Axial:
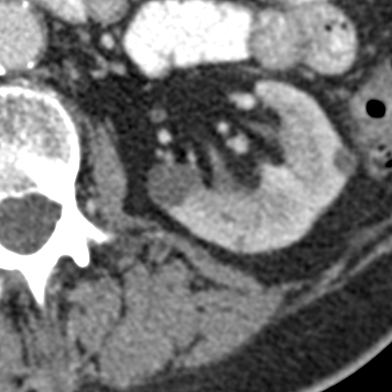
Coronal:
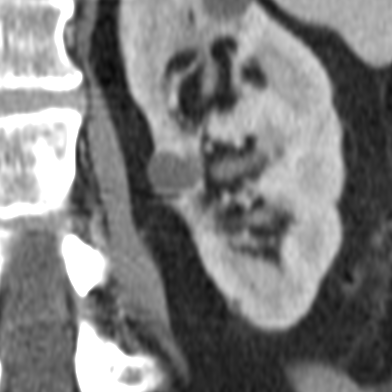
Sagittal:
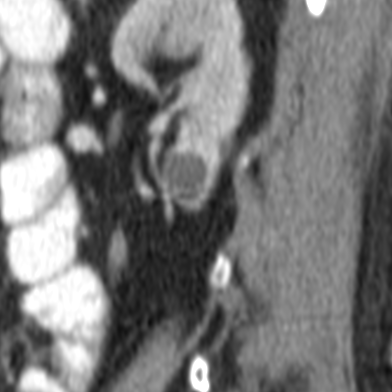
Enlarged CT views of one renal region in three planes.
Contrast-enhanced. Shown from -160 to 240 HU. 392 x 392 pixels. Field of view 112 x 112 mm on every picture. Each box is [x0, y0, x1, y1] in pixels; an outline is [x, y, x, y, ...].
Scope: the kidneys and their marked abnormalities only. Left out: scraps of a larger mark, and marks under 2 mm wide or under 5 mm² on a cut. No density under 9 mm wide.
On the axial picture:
Left kidney tissue: outline [266, 80, 284, 82, 287, 87, 298, 89, 301, 94, 309, 96, 324, 111, 327, 120, 331, 122, 332, 128, 338, 132, 341, 142, 341, 147, 336, 152, 334, 165, 347, 181, 343, 185, 343, 190, 339, 192, 338, 197, 313, 220, 310, 230, 296, 244, 277, 247, 272, 252, 245, 252, 242, 251, 244, 246, 243, 238, 241, 237, 237, 240, 237, 249, 234, 250, 231, 247, 212, 244, 210, 240, 205, 240, 198, 237, 196, 233, 191, 233, 168, 209, 179, 207, 191, 195, 203, 190, 205, 186, 210, 190, 250, 190, 261, 179, 261, 170, 269, 162, 280, 162, 282, 160, 280, 120, 270, 110, 262, 108, 258, 98, 254, 96, 254, 87, 259, 82], at the level of its mid portion.
Focal abnormality of the left kidney, medial part, 17 x 14 mm, at [146, 162, 206, 211]; attenuation near 10 HU, close to water in density.
Left renal focal abnormality, at [235, 235, 246, 253]; smaller than 5 mm in this plane.
10 x 8 mm focal abnormality of the left kidney, lateral part, at [332, 144, 362, 182].
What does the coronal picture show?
Left kidney tissue: outline [122, 0, 202, 0, 207, 14, 215, 20, 236, 20, 242, 15, 249, 3, 255, 1, 270, 19, 279, 22, 285, 30, 302, 42, 325, 70, 327, 80, 331, 85, 335, 108, 341, 122, 340, 130, 344, 157, 343, 190, 338, 205, 341, 239, 338, 255, 320, 281, 316, 298, 304, 317, 291, 329, 277, 332, 262, 331, 242, 317, 239, 306, 224, 296, 204, 267, 197, 252, 192, 229, 188, 221, 173, 203, 181, 194, 194, 187, 201, 178, 205, 180, 202, 192, 203, 207, 214, 216, 228, 235, 234, 237, 247, 232, 250, 236, 252, 248, 259, 255, 273, 258, 279, 254, 285, 225, 284, 218, 279, 214, 270, 214, 263, 223, 256, 223, 256, 217, 261, 209, 255, 193, 258, 155, 248, 143, 233, 147, 226, 143, 215, 142, 211, 134, 211, 125, 215, 115, 231, 110, 249, 90, 256, 86, 261, 81, 259, 72, 252, 64, 240, 64, 236, 49, 231, 42, 206, 41, 198, 36, 186, 41, 168, 67, 167, 97, 170, 106, 180, 119, 183, 127, 201, 139, 201, 156, 200, 158, 191, 156, 178, 157, 171, 152, 157, 151, 153, 133, 132, 96, 124, 65, 120, 29] (cut off by the picture's edge).
The left kidney has a focal abnormality of 16 x 15 mm, medial mid portion, at [144, 150, 204, 206].
Focal abnormality of the left kidney, at [200, 0, 253, 23]; partly outside the picture.
Focal abnormality of the left kidney, at [226, 299, 242, 315]; under 5 mm on this cut.
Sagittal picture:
Left kidney tissue: outline [137, 0, 234, 0, 236, 4, 242, 26, 242, 44, 248, 64, 247, 97, 234, 134, 224, 138, 219, 145, 220, 162, 211, 188, 206, 187, 207, 170, 198, 157, 172, 151, 181, 133, 190, 78, 195, 67, 194, 63, 179, 60, 174, 56, 163, 53, 153, 57, 147, 66, 148, 84, 145, 90, 126, 81, 116, 71, 110, 54, 115, 43, 115, 33] (partly outside the picture).
- 15 x 13 mm focal abnormality of the left kidney, at [162, 150, 210, 203].
- The left kidney has a focal abnormality of 6 x 4 mm, at [217, 135, 236, 161].
Axial [146, 162, 206, 211], coronal [144, 150, 204, 206] and sagittal [162, 150, 210, 203] show the same focal abnormality: left kidney, medial mid portion, 16 mm wide, 13 mm deep and 15 mm tall on these cuts.